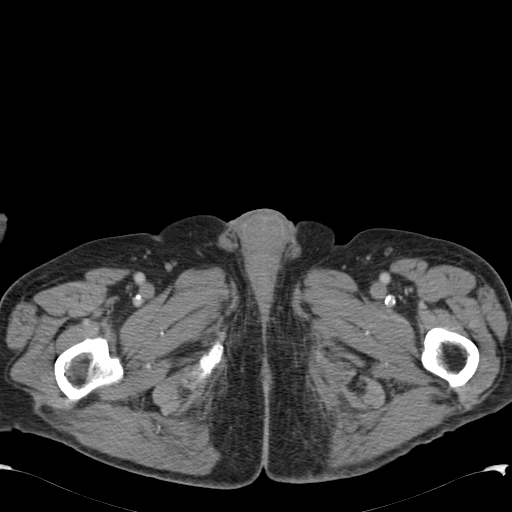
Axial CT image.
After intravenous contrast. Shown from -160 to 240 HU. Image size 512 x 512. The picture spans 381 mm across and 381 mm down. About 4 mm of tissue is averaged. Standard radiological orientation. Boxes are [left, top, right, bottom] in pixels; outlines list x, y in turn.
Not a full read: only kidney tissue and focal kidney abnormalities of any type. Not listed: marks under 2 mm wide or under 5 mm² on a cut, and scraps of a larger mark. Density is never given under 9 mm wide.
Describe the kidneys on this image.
No kidney is on this slice, which lies roughly 27 cm below the level of the kidneys.